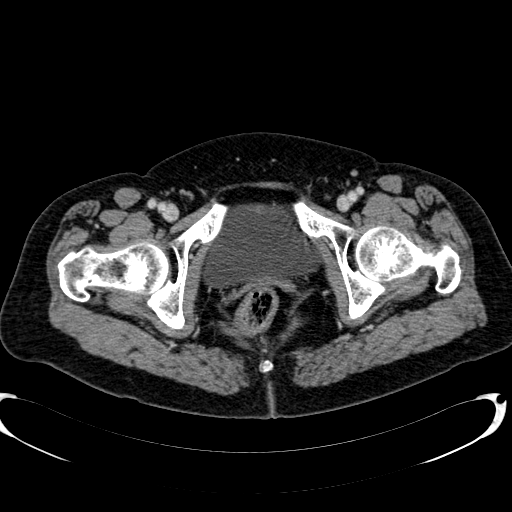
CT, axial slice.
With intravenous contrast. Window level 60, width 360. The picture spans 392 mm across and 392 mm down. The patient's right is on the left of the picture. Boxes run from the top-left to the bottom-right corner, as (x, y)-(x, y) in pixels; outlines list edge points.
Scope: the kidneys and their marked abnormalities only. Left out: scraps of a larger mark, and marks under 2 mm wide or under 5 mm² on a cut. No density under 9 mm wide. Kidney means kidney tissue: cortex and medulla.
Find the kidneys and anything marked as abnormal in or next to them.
This slice is roughly 18 cm below the level of the kidneys and shows no kidney.